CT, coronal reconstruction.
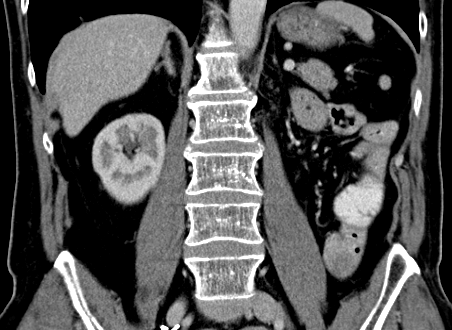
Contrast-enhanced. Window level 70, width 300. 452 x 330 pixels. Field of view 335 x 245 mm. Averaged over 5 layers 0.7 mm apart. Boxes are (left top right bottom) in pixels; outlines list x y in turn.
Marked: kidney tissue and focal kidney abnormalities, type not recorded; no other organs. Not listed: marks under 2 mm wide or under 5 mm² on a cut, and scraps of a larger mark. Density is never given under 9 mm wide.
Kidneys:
Right kidney (90 111 167 205). The left kidney is not seen on this cut.